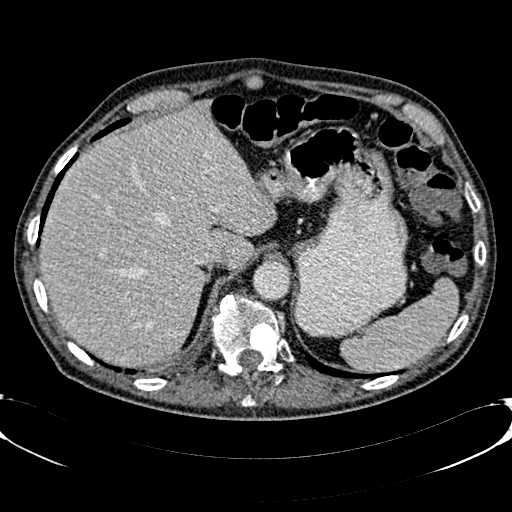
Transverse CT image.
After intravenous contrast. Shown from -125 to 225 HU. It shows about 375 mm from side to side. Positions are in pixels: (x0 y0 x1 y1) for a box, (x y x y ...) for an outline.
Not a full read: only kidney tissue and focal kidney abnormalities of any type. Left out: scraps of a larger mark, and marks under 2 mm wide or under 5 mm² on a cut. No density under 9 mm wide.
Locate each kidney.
This slice is less than 3 cm above the level of the kidneys and shows no kidney.
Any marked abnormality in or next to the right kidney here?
No.
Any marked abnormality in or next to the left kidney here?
No.